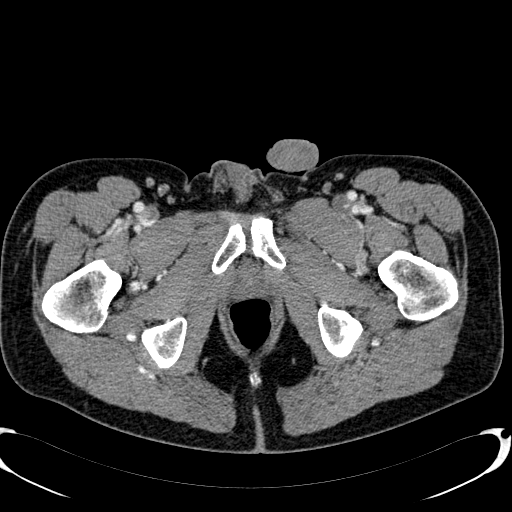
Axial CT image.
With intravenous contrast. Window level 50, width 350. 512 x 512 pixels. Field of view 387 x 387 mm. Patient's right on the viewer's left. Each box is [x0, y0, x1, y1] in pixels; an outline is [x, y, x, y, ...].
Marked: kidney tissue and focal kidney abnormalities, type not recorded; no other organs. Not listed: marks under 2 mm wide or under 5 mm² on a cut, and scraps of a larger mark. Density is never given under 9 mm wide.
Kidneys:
The slice lies below the level of the kidney, by about 26 cm; no kidney tissue is cut.